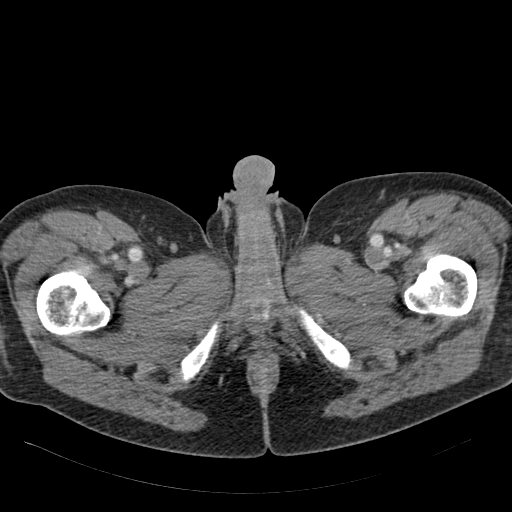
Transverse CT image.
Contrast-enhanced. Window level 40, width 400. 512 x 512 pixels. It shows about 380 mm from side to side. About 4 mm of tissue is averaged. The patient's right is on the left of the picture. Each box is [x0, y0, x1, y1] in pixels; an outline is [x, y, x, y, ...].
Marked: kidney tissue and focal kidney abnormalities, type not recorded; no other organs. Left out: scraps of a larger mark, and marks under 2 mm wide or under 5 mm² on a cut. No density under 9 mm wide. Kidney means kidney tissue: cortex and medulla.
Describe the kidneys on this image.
No kidney is on this slice, which lies roughly 23 cm below the level of the kidneys.